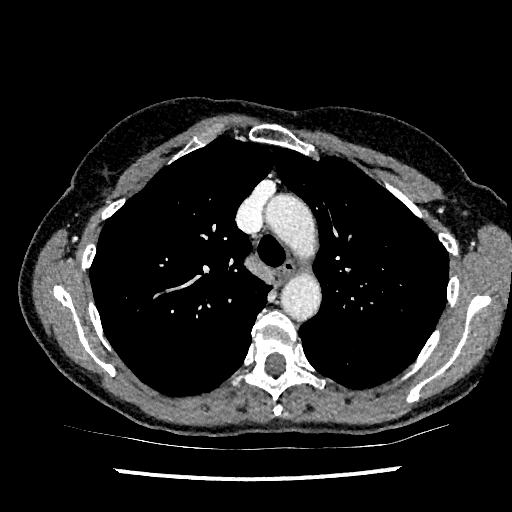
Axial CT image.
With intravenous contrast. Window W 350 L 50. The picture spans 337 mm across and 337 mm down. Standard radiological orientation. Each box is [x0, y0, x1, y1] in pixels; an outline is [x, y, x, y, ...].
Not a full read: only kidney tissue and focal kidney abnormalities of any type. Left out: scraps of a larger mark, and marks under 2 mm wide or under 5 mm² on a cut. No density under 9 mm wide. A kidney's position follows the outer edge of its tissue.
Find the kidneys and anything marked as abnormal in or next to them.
The slice lies above the level of the kidneys, by roughly 19 cm; no kidney tissue is cut.